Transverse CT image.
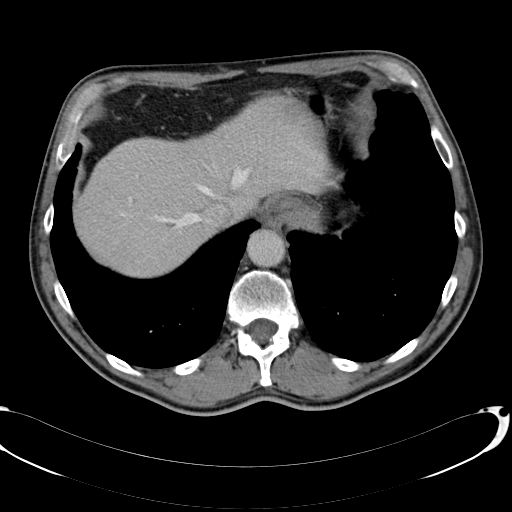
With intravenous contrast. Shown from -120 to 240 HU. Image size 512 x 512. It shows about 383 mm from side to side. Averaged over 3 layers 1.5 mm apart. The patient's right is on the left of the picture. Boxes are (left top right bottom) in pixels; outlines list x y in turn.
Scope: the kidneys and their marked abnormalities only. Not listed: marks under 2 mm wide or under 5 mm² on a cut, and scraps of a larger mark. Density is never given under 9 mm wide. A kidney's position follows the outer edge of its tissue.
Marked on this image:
No kidney is on this slice, which lies about 4 cm above the level of the kidneys.